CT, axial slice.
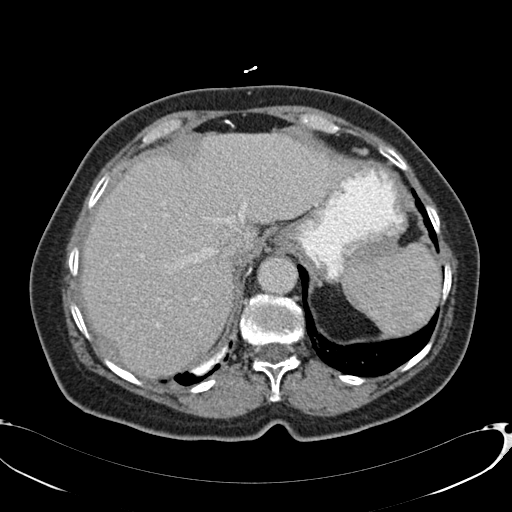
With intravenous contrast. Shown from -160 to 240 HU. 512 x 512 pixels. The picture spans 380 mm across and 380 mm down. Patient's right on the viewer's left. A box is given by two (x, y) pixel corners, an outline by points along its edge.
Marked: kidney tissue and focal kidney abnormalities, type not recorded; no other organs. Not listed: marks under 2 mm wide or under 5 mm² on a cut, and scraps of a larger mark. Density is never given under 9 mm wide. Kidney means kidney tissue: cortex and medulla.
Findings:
No kidney is on this slice, which lies roughly 3 cm above the level of the kidneys.